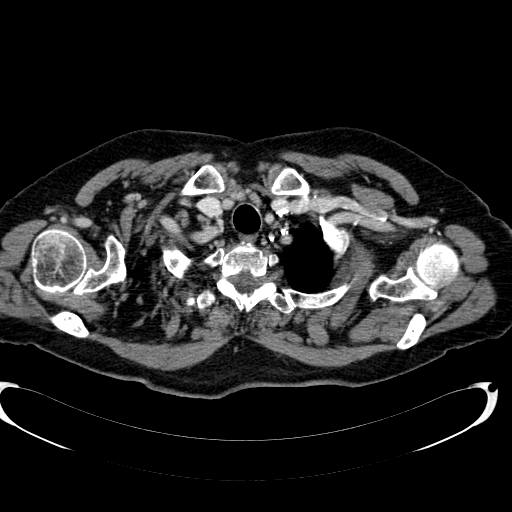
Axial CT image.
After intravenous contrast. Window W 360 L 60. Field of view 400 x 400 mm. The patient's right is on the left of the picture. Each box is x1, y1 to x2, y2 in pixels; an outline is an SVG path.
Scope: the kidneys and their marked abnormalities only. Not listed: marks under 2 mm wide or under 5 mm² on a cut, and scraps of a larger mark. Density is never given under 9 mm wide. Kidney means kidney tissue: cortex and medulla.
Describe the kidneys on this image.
No kidney is on this slice, which lies roughly 28 cm above the level of the kidneys.